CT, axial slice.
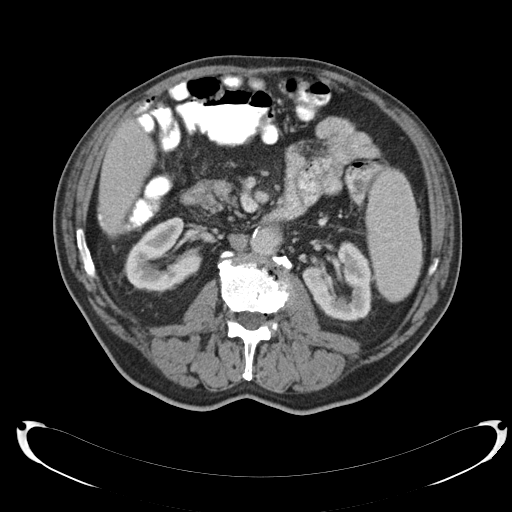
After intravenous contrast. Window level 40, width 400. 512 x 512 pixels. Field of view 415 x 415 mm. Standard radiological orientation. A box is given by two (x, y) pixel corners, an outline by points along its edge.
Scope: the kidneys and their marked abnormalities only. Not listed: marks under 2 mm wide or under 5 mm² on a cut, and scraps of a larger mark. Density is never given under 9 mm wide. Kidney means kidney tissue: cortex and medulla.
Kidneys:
Right kidney (123, 216)-(202, 293), cut through its interpolar region. Left kidney tissue: (300, 241)-(373, 323), at the level of its interpolar region.
No focal abnormality is marked in either kidney on this image.